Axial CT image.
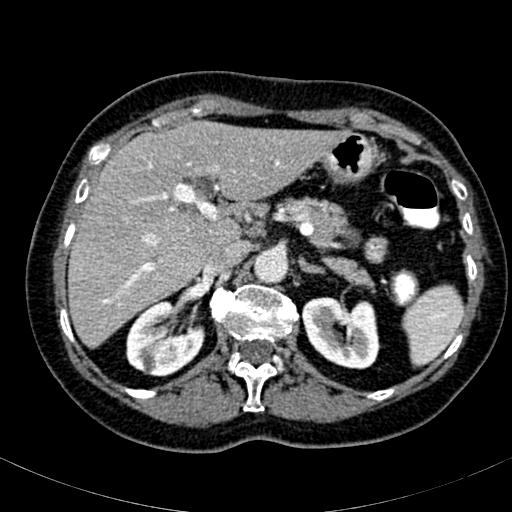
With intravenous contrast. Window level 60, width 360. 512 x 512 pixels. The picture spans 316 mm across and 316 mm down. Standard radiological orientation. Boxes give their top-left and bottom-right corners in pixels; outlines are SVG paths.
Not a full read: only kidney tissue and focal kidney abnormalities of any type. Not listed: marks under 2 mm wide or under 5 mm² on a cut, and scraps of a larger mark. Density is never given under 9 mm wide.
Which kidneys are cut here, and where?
Right kidney tissue: outline M164 302L170 303L173 311L169 316H166L162 320L157 331H165L166 339H168L169 337H179L180 335H187L194 329H201L204 332V337L203 345L199 349V352L196 354L193 360L189 361L186 365L182 366L178 371H174L173 373L162 377H156L151 376L150 373L155 366V362L151 356H147L143 361V366L145 371H139L137 368H134L129 363L126 356V340L131 330V327L134 325V322L137 321L146 312L147 309H150L152 306H156Z, cut through its interpolar region. Left kidney tissue: outline M318 298H331L332 300L337 301L348 313H351L353 308L356 305H359L360 303H368L371 306L374 313V321L376 322V331L378 332L379 344L378 355L376 356V360L374 361L373 365H370L369 367L363 369L348 368L341 365H337L333 361L327 360L325 356L321 355L314 348L313 344L309 340L308 335L306 334L305 322L303 321V308L305 307L308 301L317 300Z.
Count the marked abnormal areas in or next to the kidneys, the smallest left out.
One.
- The right kidney has an abnormality of 11 by 8 mm, posterolateral part, at x1=142 y1=355 x2=156 y2=374.
No abnormality is recorded in the left kidney on this cut.